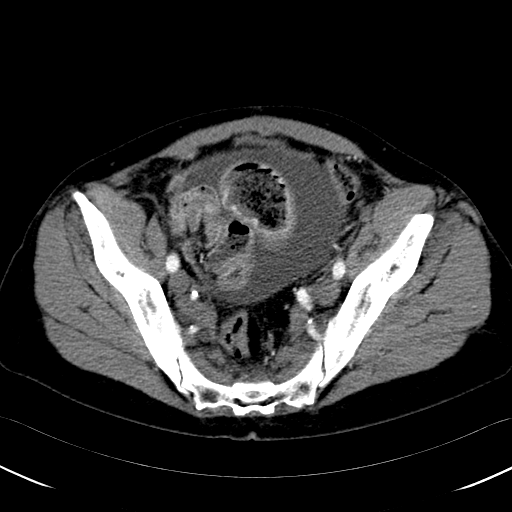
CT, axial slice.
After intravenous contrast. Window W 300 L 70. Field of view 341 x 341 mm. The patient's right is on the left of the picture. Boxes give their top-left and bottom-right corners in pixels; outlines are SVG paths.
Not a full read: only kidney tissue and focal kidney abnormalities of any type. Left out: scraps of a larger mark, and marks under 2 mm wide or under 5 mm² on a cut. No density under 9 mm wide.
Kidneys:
The slice lies below the level of the kidneys, by roughly 13 cm; no kidney tissue is cut.